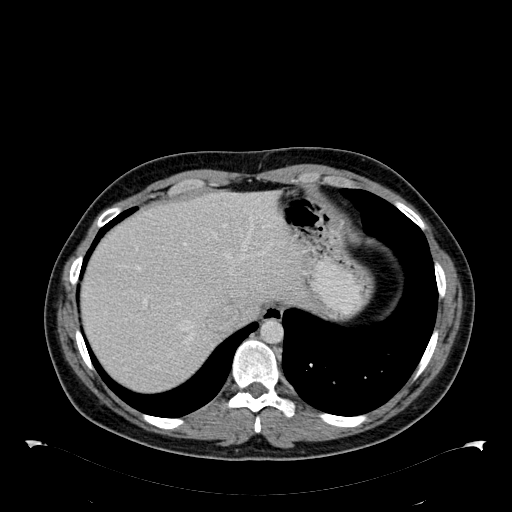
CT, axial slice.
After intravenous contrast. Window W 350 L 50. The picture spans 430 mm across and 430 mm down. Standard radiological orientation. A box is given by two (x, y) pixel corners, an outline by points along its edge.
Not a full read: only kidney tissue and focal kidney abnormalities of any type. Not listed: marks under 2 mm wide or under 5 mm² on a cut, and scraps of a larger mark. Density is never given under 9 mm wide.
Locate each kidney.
The slice lies above the level of the kidneys, by about 5 cm; no kidney tissue is cut.
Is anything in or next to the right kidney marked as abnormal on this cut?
No.
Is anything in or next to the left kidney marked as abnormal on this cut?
No.